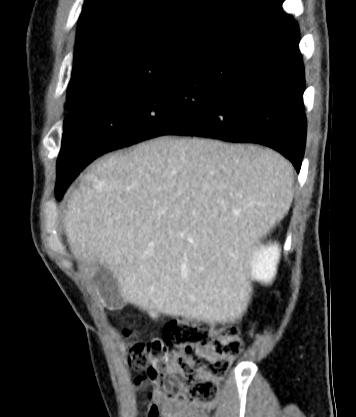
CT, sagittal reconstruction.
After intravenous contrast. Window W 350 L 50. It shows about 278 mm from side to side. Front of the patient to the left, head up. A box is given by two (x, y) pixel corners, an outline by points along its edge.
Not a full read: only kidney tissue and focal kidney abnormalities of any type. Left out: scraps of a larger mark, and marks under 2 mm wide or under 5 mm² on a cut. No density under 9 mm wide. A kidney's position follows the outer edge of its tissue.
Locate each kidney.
The right renal parenchyma is at (250, 243)-(282, 286).
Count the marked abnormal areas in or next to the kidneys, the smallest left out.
None.
The right kidney shows no marked focal abnormality here.